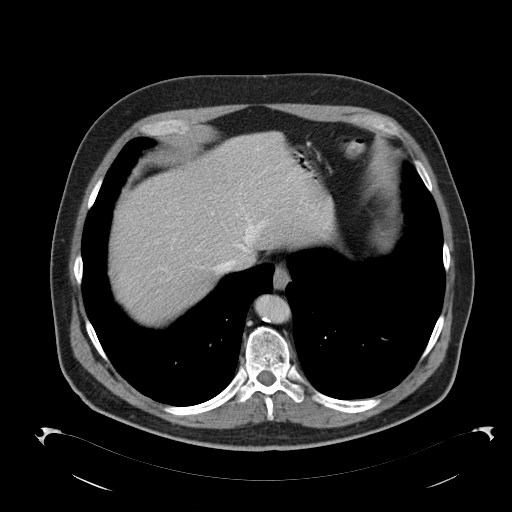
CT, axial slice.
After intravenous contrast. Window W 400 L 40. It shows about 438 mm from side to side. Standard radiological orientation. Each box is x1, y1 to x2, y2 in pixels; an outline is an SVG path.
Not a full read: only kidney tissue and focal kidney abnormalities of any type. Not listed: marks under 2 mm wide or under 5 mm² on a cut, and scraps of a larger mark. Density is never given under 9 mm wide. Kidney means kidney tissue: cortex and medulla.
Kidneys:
No kidney is on this slice, which lies roughly 6 cm above the level of the kidneys.